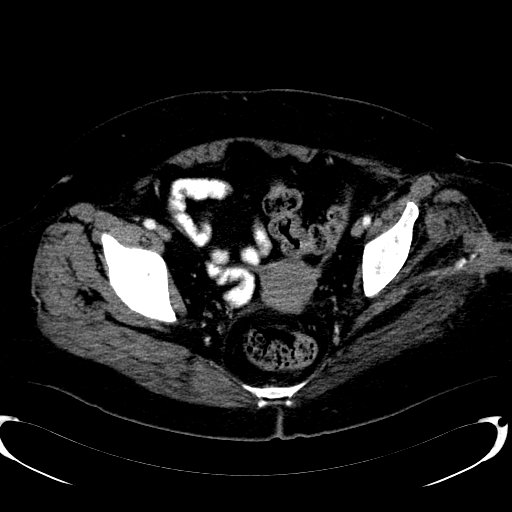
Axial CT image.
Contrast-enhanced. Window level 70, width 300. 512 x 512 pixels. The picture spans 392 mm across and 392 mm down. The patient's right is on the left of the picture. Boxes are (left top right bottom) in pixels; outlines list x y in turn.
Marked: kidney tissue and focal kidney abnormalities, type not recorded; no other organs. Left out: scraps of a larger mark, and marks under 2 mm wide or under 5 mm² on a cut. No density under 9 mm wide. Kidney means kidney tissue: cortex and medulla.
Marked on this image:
This slice is roughly 16 cm below the level of the kidneys and shows no kidney.